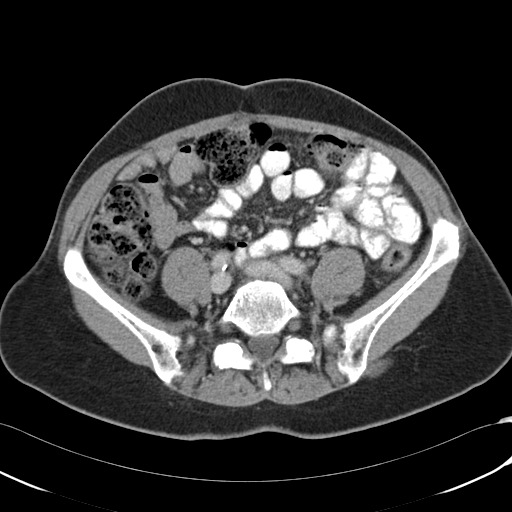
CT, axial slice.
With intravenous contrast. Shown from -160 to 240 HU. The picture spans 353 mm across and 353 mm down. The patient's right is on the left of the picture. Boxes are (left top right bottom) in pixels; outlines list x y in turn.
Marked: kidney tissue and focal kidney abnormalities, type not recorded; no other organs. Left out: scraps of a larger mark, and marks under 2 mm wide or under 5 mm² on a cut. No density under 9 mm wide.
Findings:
This slice is about 4 cm below the level of the kidneys and shows no kidney.